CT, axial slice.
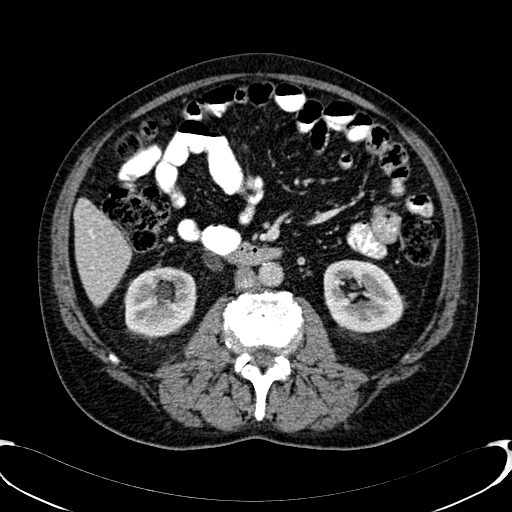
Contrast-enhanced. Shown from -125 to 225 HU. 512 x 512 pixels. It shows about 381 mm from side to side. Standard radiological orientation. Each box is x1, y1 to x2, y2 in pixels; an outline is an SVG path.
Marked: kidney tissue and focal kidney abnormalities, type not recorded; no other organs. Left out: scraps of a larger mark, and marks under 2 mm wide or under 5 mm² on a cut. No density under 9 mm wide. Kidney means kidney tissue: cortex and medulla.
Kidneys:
Right kidney tissue: x1=123 y1=265 x2=198 y2=339. Left kidney x1=322 y1=258 x2=405 y2=334.
No lesion is recorded in either kidney on this cut.